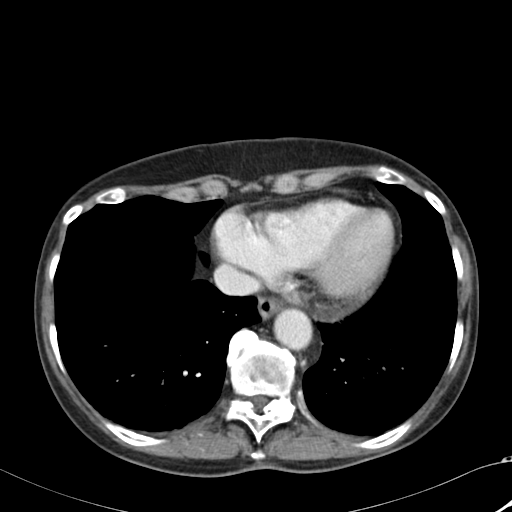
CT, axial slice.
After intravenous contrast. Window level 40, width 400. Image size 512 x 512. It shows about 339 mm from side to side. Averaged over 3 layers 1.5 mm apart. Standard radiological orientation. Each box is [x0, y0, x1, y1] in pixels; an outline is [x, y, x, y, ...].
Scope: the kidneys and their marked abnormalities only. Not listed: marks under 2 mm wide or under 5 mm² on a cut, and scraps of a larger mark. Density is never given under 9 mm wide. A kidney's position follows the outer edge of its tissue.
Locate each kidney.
No kidney is on this slice, which lies about 5 cm above the level of the kidney.
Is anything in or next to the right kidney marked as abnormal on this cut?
No.
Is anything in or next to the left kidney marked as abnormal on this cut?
No.